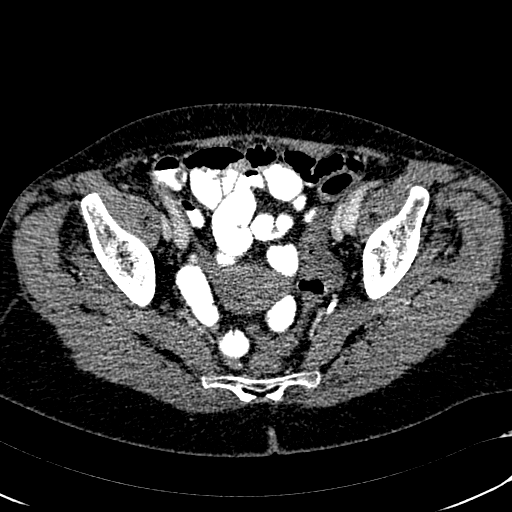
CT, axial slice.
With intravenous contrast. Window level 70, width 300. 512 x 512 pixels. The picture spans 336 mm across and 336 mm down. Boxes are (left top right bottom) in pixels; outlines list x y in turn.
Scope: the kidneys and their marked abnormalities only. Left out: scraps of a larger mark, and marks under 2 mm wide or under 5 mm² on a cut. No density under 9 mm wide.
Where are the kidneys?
The slice lies below the level of the kidneys, by about 12 cm; no kidney tissue is cut.
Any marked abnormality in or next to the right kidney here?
No.
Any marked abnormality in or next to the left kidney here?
No.